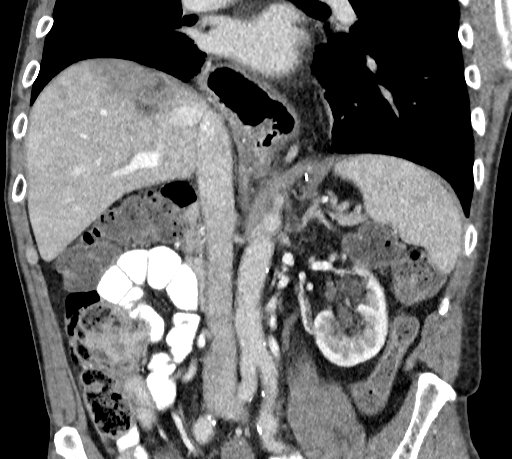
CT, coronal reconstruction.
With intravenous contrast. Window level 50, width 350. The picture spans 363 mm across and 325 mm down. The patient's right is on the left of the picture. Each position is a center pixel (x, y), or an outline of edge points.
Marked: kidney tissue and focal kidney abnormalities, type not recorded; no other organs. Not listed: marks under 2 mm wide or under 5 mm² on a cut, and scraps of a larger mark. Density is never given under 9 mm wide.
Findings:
The right kidney is not seen on this cut. Left kidney tissue: outline (359, 269) (365, 270) (373, 276) (382, 289) (386, 303) (387, 329) (384, 344) (377, 355) (368, 361) (360, 363) (354, 367) (347, 368) (336, 365) (324, 356) (316, 343) (316, 339) (314, 336) (314, 322) (316, 316) (321, 311) (330, 310) (336, 317) (338, 332) (342, 333) (349, 338) (351, 338) (360, 331) (362, 328) (360, 323) (361, 317) (357, 312) (356, 307) (361, 302) (366, 292) (369, 278) (365, 273) (362, 273).
The left kidney shows no marked focal lesion here.